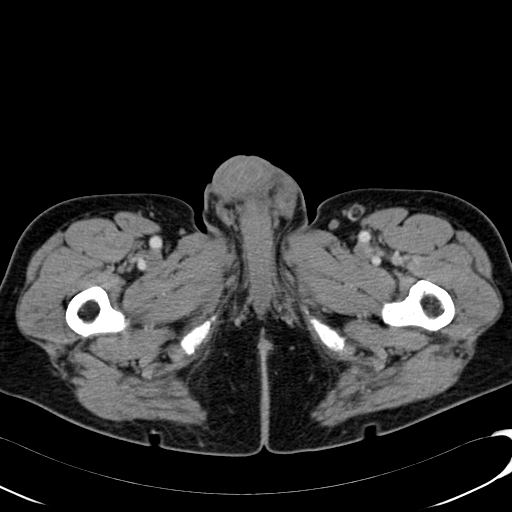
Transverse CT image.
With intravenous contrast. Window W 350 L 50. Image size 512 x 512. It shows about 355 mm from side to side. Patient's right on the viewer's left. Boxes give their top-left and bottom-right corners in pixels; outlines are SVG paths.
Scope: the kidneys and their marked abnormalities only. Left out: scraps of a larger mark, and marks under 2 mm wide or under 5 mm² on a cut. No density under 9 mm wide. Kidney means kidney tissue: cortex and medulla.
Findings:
The slice lies below the level of the kidneys, by about 23 cm; no kidney tissue is cut.